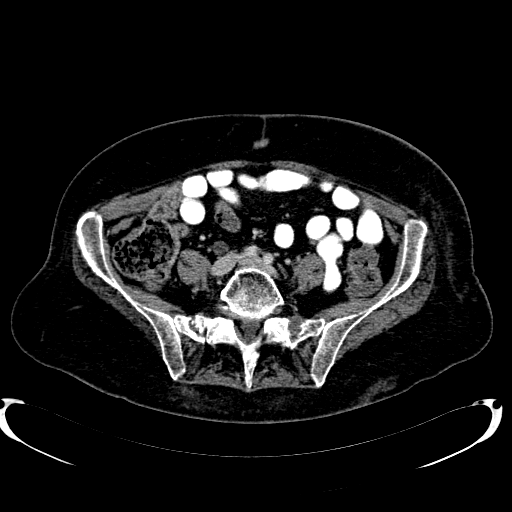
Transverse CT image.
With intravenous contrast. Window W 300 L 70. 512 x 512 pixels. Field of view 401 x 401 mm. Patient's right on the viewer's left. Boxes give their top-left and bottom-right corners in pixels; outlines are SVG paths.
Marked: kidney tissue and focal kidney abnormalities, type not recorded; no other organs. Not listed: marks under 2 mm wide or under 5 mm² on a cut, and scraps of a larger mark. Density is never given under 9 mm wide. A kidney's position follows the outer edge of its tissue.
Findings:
No kidney is on this slice, which lies about 3 cm below the level of the kidneys.